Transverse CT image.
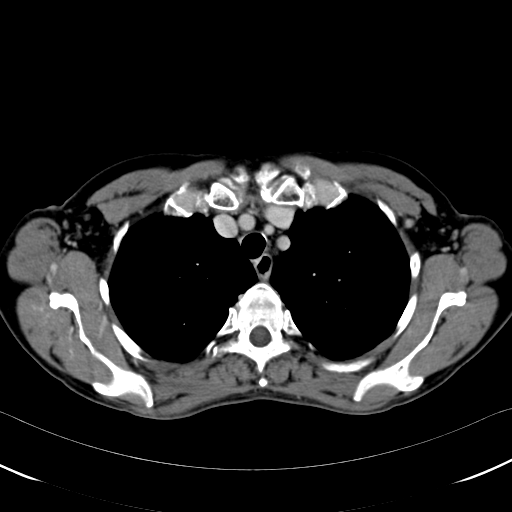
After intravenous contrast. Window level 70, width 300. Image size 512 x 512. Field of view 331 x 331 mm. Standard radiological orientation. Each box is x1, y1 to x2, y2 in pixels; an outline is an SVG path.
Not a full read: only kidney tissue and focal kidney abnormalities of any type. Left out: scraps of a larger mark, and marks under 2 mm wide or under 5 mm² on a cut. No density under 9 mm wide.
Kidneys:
The slice lies above the level of the kidneys, by roughly 20 cm; no kidney tissue is cut.